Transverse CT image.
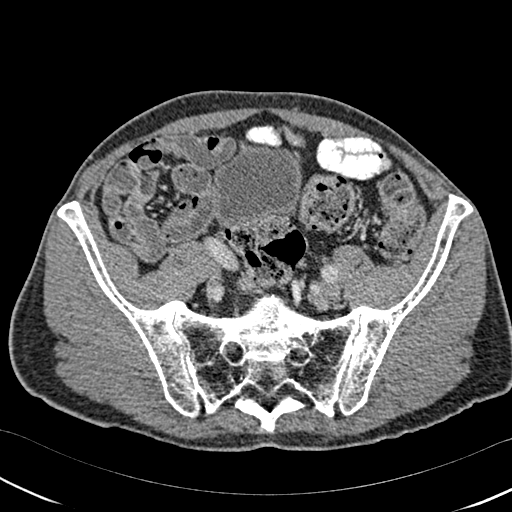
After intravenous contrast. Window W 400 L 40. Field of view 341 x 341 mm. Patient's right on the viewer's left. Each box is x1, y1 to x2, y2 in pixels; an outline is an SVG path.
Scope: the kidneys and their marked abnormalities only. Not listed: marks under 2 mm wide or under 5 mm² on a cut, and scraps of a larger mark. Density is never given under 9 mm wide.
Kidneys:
No kidney is on this slice, which lies roughly 10 cm below the level of the kidneys.